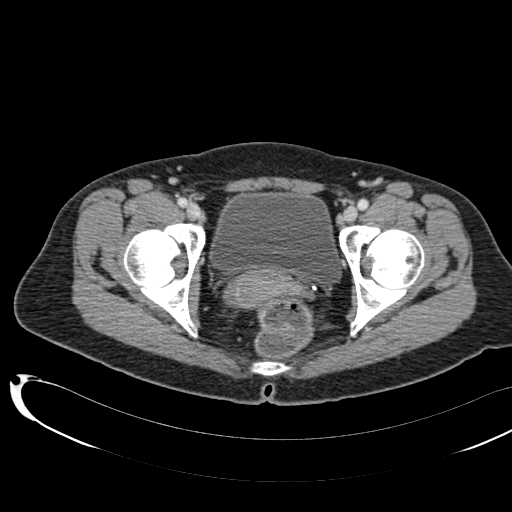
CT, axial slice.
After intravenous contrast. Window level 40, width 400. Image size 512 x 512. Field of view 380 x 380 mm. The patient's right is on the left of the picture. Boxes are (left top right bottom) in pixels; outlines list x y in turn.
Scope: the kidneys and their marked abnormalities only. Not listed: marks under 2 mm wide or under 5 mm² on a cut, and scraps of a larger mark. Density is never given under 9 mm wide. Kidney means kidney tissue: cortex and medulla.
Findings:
The slice lies below the level of the kidneys, by about 16 cm; no kidney tissue is cut.